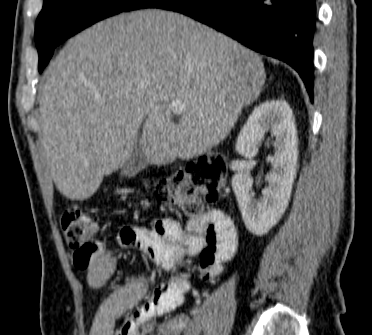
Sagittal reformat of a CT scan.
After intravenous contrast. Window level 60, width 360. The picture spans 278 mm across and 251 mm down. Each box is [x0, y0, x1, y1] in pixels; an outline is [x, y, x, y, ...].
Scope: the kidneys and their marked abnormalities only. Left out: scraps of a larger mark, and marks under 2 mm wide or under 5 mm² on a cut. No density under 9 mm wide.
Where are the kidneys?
Right kidney tissue: [230, 98, 300, 237].
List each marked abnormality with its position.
No lesion is recorded in the right kidney on this cut.